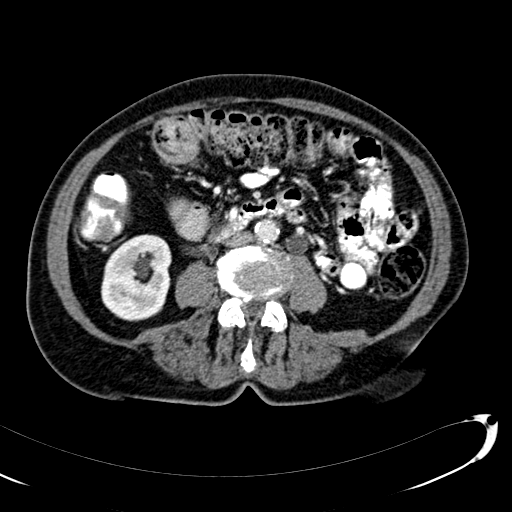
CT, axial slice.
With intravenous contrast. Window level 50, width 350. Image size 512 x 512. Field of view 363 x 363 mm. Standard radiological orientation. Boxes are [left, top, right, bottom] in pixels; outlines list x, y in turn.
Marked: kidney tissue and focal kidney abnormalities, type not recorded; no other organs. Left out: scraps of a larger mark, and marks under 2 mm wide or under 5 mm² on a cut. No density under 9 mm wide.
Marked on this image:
Right kidney [99, 233, 173, 322]. No left kidney on this image.
No focal abnormality is recorded in the right kidney on this cut.